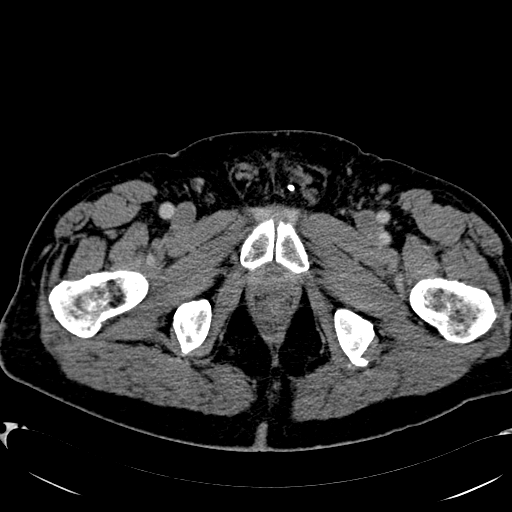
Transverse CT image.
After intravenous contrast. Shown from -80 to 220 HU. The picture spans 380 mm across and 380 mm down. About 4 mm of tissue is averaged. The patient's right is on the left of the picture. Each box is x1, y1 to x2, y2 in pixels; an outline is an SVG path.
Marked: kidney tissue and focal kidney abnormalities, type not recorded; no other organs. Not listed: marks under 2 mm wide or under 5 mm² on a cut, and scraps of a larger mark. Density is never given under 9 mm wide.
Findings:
The slice lies below the level of the kidney, by roughly 22 cm; no kidney tissue is cut.